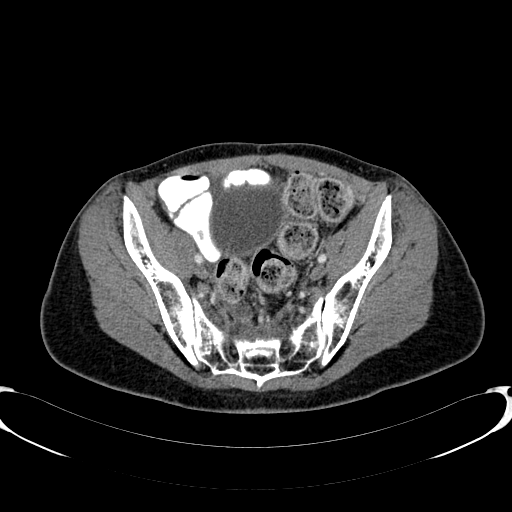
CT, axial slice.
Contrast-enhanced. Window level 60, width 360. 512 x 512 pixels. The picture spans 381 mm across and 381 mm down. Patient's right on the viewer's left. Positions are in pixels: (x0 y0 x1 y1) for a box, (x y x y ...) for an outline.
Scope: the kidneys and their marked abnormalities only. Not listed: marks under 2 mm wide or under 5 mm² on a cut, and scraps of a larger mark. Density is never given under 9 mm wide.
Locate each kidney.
This slice is roughly 9 cm below the level of the kidneys and shows no kidney.
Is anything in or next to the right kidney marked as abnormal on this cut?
No.
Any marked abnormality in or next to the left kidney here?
No.